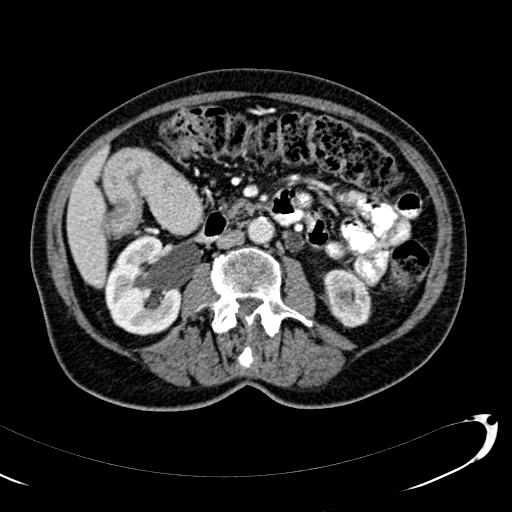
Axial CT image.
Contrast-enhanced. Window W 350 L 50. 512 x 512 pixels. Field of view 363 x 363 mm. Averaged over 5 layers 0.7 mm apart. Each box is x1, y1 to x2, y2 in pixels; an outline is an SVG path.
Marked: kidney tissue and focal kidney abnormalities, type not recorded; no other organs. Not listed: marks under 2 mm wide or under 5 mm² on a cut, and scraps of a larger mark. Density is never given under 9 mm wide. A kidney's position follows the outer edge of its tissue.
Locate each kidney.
Right kidney x1=104 y1=235 x2=183 y2=336, cut through its mid portion. The left renal parenchyma is at x1=322 y1=267 x2=373 y2=329, cut through its lower pole.
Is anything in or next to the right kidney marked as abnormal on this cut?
No. The right kidney shows no marked lesion here.
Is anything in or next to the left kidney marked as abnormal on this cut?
No. The left kidney shows no marked lesion here.